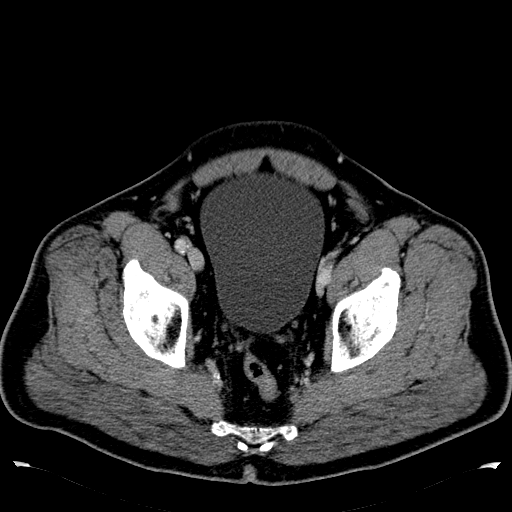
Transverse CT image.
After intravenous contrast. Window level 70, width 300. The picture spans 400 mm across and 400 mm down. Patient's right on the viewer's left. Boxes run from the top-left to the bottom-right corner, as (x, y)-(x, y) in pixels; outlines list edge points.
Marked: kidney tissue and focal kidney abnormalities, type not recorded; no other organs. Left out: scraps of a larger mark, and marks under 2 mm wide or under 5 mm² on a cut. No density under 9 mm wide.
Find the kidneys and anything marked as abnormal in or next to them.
The slice lies below the level of the kidneys, by about 15 cm; no kidney tissue is cut.